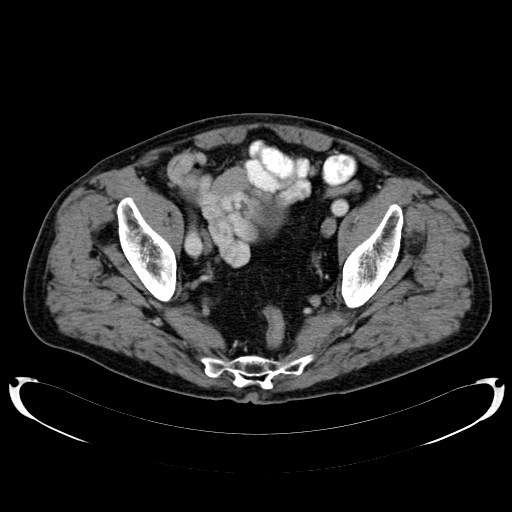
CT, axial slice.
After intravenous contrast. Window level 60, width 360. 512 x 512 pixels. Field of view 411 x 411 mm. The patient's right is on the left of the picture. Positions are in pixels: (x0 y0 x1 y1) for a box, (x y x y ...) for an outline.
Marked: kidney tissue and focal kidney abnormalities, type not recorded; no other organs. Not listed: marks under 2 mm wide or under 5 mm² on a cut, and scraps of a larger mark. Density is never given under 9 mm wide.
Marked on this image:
This slice is about 10 cm below the level of the kidneys and shows no kidney.